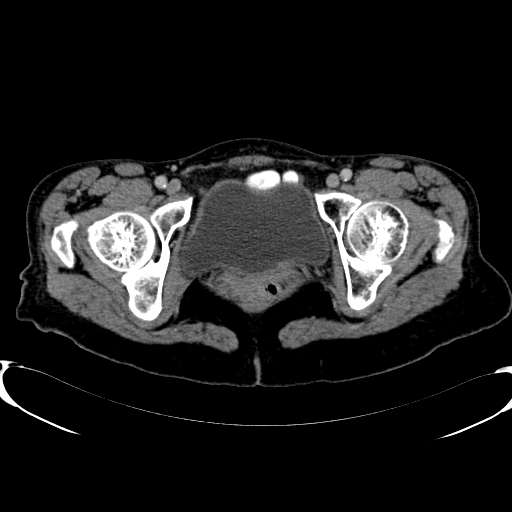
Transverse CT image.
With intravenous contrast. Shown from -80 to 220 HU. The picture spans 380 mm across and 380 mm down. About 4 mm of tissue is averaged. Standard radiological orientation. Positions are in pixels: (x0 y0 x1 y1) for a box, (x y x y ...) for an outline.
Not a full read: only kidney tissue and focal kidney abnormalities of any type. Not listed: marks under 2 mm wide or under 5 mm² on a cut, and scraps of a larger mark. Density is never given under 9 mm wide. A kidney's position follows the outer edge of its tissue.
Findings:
This slice is roughly 15 cm below the level of the kidneys and shows no kidney.